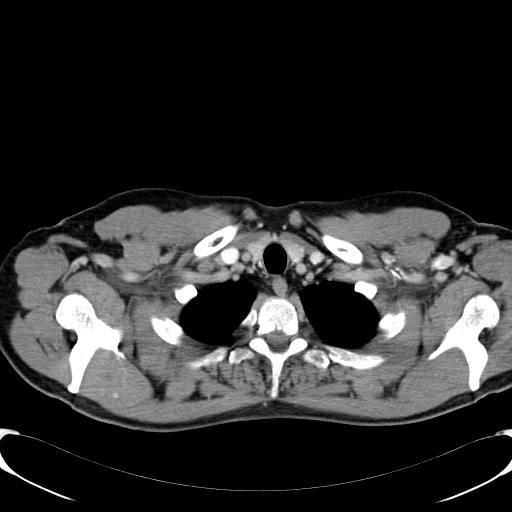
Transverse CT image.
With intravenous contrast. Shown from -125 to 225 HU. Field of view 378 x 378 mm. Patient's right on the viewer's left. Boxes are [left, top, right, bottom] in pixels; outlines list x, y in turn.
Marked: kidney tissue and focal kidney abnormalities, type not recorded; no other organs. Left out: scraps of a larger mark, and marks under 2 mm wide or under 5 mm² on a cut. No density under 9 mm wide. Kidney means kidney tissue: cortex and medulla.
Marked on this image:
No kidney is on this slice, which lies roughly 28 cm above the level of the kidney.